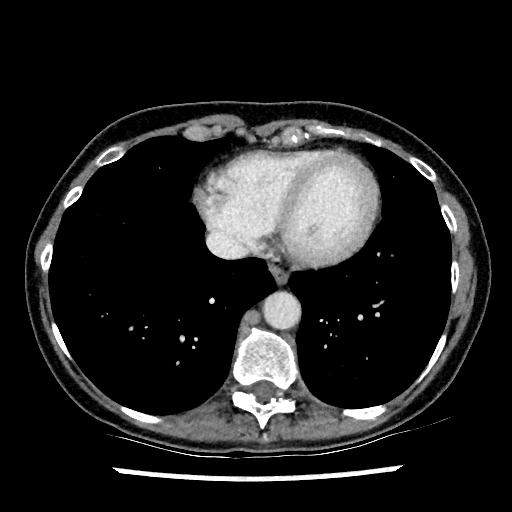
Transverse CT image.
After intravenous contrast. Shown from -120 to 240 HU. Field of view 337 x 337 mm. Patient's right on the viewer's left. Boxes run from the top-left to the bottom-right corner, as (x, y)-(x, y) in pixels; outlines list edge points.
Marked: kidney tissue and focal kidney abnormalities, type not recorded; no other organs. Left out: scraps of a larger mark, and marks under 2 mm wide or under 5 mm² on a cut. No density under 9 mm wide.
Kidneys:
This slice is roughly 6 cm above the level of the kidneys and shows no kidney.